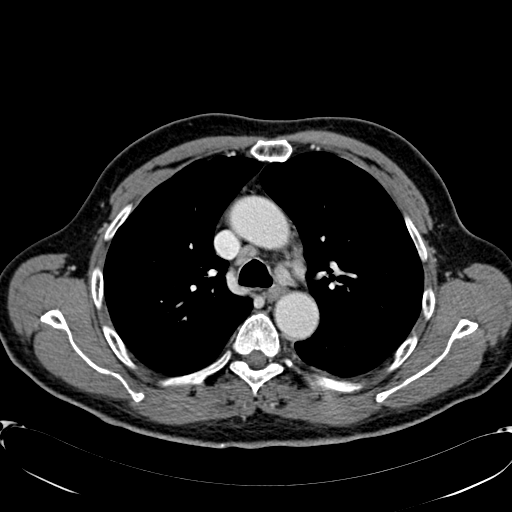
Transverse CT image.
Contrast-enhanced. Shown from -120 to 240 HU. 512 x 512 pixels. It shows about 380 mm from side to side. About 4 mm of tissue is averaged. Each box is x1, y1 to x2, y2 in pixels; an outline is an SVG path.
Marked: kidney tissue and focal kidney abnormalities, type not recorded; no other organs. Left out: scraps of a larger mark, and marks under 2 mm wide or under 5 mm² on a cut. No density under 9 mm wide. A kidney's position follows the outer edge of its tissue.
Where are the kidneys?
No kidney is on this slice, which lies roughly 18 cm above the level of the kidney.
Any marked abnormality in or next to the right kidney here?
No.
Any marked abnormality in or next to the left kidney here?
No.